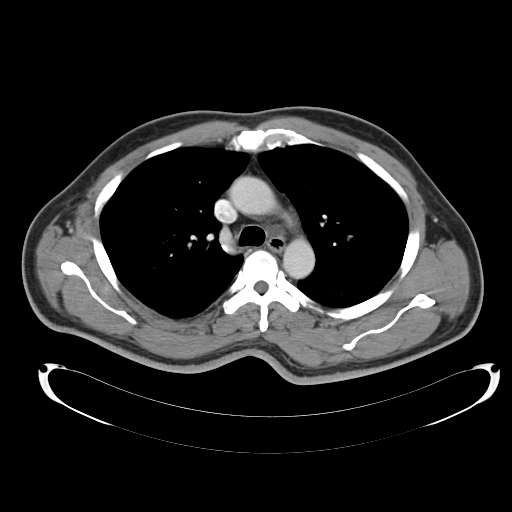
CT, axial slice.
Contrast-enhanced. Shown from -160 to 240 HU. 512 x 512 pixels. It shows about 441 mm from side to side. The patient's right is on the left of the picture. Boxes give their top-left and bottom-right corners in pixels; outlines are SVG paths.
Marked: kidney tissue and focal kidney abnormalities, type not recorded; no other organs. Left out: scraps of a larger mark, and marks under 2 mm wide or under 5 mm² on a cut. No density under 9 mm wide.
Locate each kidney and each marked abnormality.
This slice is roughly 16 cm above the level of the kidneys and shows no kidney.